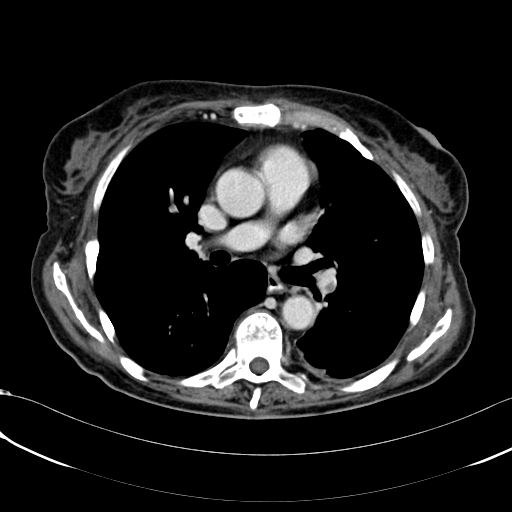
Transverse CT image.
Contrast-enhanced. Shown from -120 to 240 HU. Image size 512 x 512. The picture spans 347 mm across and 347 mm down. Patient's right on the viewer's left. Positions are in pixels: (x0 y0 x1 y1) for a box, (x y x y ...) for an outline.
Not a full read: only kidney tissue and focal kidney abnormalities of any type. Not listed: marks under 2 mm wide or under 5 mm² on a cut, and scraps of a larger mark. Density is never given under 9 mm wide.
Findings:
The slice lies above the level of the kidneys, by about 10 cm; no kidney tissue is cut.